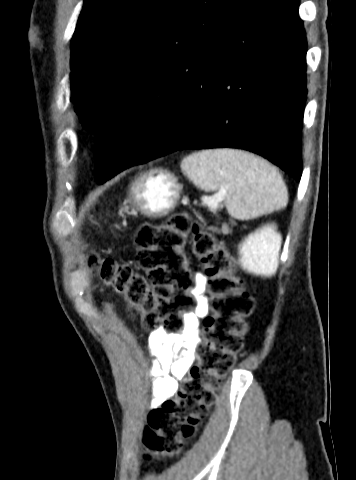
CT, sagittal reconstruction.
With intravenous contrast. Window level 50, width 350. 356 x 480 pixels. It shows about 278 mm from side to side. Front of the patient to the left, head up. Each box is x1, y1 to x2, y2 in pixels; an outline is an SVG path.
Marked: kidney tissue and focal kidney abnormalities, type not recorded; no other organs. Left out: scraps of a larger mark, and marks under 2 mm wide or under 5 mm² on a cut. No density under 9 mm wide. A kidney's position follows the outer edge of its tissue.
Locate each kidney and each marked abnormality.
Left kidney x1=237 y1=223 x2=282 y2=277.
No focal abnormality is recorded in the left kidney on this cut.